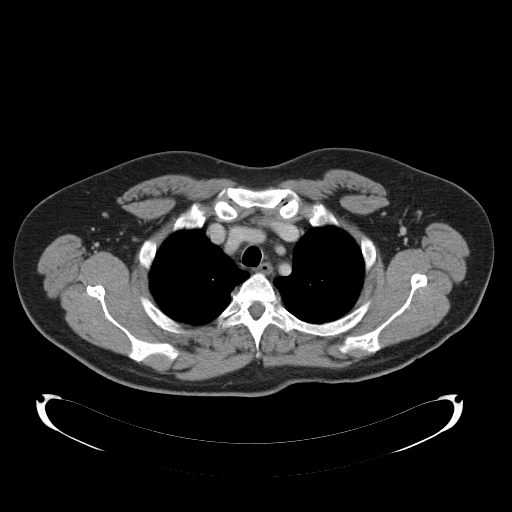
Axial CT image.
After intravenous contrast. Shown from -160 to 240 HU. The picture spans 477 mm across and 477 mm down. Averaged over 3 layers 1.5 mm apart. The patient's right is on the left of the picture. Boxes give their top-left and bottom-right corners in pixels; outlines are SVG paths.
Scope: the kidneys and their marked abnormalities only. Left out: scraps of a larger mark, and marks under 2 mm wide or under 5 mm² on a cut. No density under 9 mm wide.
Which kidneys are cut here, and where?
No kidney is on this slice, which lies roughly 22 cm above the level of the kidneys.
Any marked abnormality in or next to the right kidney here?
No.
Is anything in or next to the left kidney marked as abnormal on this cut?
No.